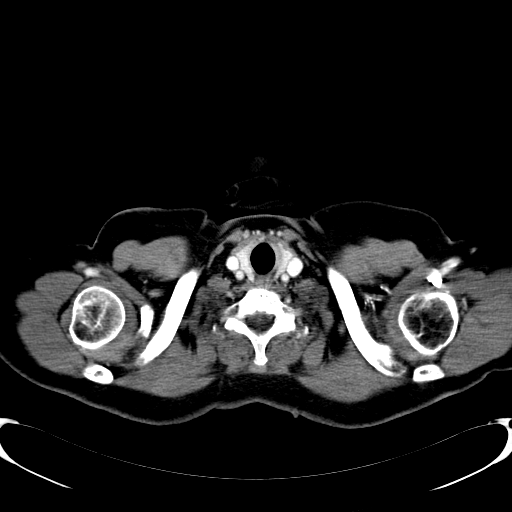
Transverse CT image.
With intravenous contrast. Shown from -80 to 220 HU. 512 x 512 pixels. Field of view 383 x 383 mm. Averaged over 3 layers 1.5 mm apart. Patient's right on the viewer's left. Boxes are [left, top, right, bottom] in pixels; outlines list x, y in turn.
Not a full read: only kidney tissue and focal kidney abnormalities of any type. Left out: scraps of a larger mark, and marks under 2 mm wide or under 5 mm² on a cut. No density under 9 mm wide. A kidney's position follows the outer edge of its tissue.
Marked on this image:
No kidney is on this slice, which lies about 27 cm above the level of the kidneys.